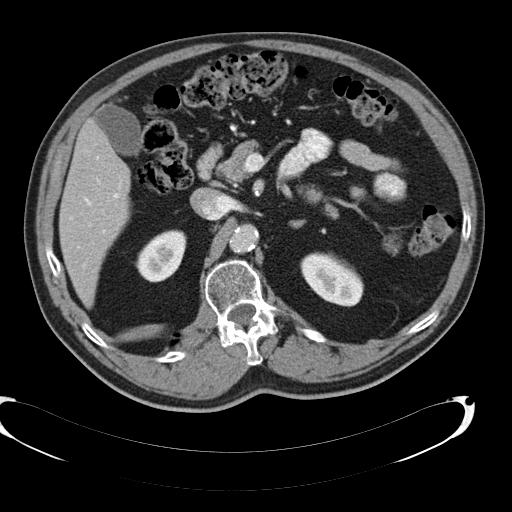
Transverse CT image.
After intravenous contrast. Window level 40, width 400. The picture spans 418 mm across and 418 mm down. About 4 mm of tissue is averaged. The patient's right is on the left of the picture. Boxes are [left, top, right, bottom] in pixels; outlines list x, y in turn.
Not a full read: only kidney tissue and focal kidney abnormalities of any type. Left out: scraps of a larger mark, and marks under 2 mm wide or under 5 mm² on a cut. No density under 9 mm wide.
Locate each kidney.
Right kidney tissue: outline [169, 232, 179, 232, 184, 234, 186, 241, 184, 256, 181, 259, 179, 267, 171, 276, 162, 280, 158, 280, 157, 282, 152, 282, 151, 280, 148, 280, 142, 276, 140, 269, 138, 268, 138, 258, 140, 257, 143, 249, 153, 239, 155, 239, 159, 235]; the slice crosses its upper third. Left kidney tissue: outline [314, 254, 332, 256, 350, 269, 352, 269, 361, 280, 361, 283, 363, 284, 363, 294, 361, 295, 361, 298, 358, 303, 354, 306, 343, 306, 331, 303, 323, 299, 310, 287, 310, 285, 306, 282, 303, 269, 301, 268, 301, 263, 303, 262, 305, 257], at the level of its upper third.
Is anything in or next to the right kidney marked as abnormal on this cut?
No. No focal lesion is recorded in the right kidney on this cut.
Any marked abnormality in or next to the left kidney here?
No. The left kidney shows no marked focal lesion here.